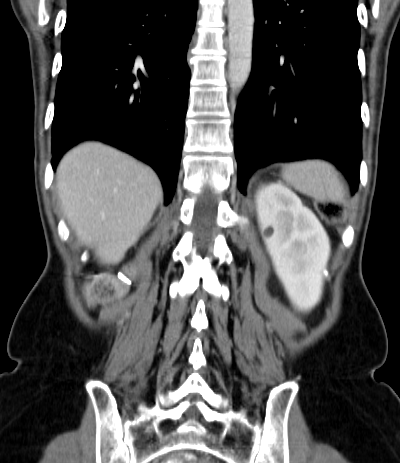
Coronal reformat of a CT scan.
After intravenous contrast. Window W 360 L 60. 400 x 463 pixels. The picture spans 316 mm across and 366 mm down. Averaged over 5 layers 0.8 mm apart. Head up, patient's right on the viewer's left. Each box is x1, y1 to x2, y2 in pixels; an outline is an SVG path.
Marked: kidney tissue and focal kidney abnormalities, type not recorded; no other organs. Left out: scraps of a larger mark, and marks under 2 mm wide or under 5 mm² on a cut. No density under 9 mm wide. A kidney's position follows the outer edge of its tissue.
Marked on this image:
The right kidney is not seen on this cut. Left kidney tissue: outline M271 184H281L294 192L306 208L314 213V215L322 225L328 237L329 257L323 272L324 282L322 290L315 305L311 309L305 311H299L296 308L291 297L281 282L269 250L264 240L270 238L274 231L271 226H269L262 230V225L259 221V214L256 207V200L258 192H261L268 188Z.
11 x 8 mm abnormality of the left kidney, medial part, at x1=262 y1=225 x2=275 y2=240.